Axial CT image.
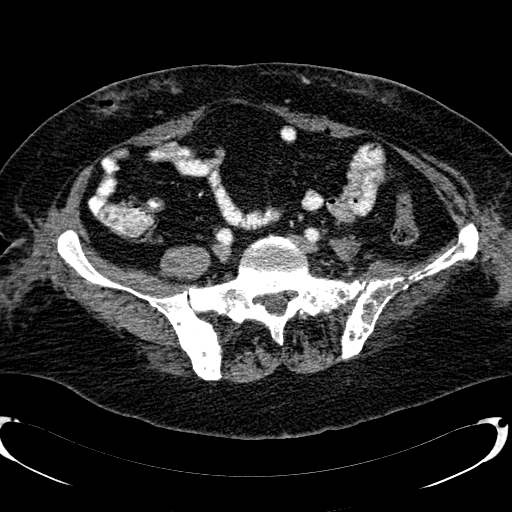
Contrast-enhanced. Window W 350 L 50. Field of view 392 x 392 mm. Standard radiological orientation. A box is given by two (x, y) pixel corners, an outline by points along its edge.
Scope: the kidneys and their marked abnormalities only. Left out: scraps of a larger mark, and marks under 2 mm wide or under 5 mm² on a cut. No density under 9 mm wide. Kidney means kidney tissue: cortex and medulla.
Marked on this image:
No kidney is on this slice, which lies roughly 7 cm below the level of the kidneys.